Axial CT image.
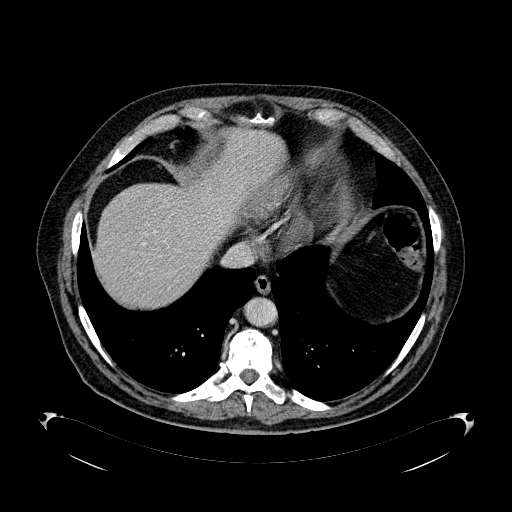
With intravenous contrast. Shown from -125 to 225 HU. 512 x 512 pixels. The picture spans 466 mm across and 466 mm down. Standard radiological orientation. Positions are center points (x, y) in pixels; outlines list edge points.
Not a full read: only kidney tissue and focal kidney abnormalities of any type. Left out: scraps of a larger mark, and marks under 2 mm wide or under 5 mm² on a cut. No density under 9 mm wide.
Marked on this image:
No kidney is on this slice, which lies roughly 9 cm above the level of the kidneys.